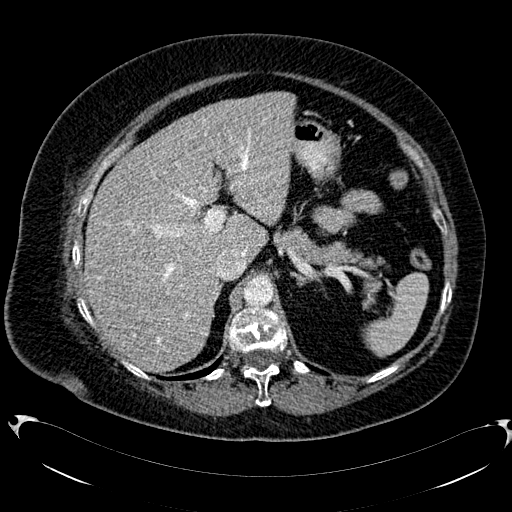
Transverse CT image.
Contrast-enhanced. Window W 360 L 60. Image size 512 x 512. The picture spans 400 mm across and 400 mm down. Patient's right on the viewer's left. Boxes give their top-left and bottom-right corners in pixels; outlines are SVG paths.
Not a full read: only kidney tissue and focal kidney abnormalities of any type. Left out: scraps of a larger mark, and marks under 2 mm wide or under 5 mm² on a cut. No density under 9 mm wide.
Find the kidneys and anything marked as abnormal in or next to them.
This slice is less than 3 cm above the level of the kidneys and shows no kidney.